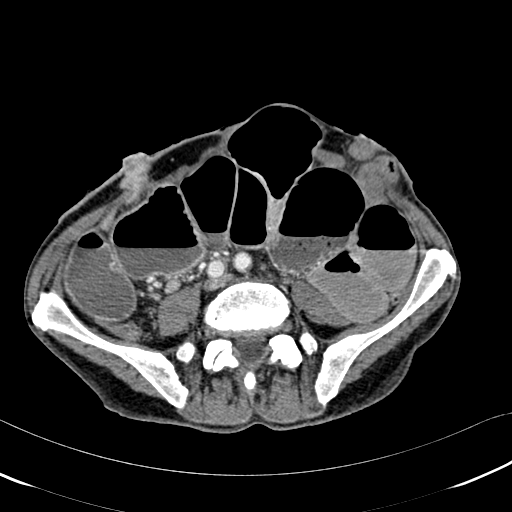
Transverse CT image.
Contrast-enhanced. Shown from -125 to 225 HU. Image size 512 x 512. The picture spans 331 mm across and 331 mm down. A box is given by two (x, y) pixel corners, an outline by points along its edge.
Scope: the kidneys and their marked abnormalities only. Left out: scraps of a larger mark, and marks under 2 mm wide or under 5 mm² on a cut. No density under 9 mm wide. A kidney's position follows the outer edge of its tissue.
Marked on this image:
The slice lies below the level of the kidneys, by roughly 8 cm; no kidney tissue is cut.